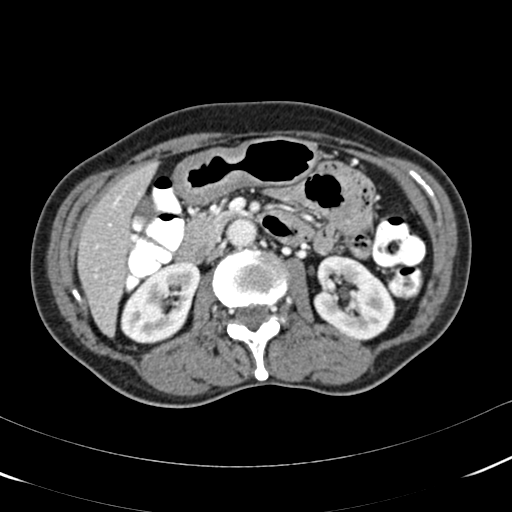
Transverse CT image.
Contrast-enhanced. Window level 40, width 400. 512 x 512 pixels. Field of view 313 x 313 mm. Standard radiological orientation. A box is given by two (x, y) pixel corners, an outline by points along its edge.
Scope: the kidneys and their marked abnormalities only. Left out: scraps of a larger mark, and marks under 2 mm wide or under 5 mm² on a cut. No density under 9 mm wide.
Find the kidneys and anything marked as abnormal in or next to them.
The right renal parenchyma is at (119, 261)-(202, 344), at the level of its lower pole. Left kidney (312, 255)-(396, 342).
Abnormality of the right kidney, at (158, 298)-(164, 307); only its edge is cut here.
The left kidney shows no marked abnormality here.